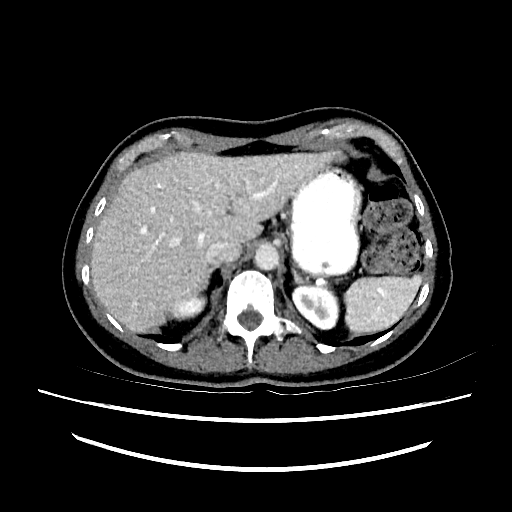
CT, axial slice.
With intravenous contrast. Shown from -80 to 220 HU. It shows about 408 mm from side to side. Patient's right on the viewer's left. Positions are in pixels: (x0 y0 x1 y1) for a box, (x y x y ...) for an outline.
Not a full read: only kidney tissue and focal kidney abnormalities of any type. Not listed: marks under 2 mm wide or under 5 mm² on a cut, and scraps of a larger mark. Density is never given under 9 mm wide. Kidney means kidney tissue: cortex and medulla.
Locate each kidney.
Right kidney (177 297 208 318), at the level of its upper third. Left kidney tissue: (291 285 340 332); the slice crosses its upper third.
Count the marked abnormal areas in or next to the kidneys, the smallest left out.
None.
No focal abnormality is recorded in either kidney on this cut.